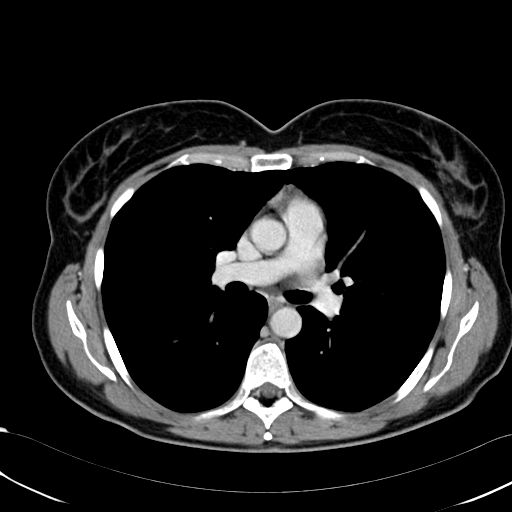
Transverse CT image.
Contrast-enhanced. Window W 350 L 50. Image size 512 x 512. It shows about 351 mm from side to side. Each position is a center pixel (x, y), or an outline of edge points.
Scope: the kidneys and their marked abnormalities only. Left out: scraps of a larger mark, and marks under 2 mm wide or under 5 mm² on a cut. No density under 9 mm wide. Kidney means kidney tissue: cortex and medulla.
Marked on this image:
This slice is roughly 13 cm above the level of the kidneys and shows no kidney.